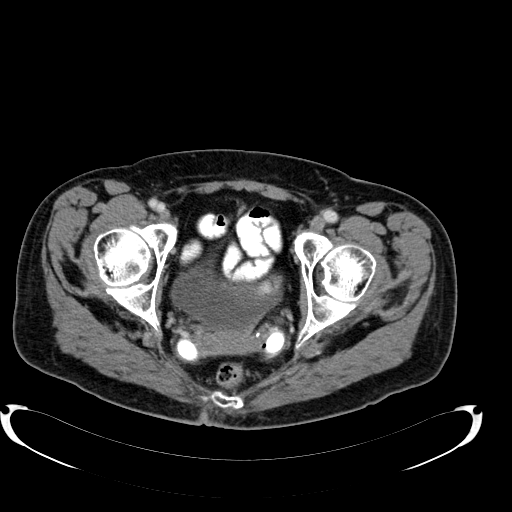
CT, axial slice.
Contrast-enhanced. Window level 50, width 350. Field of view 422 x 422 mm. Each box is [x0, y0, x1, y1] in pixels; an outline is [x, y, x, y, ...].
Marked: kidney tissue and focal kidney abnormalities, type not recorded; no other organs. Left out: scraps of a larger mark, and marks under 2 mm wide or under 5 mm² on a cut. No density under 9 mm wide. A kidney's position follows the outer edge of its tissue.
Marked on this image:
The slice lies below the level of the kidneys, by roughly 18 cm; no kidney tissue is cut.